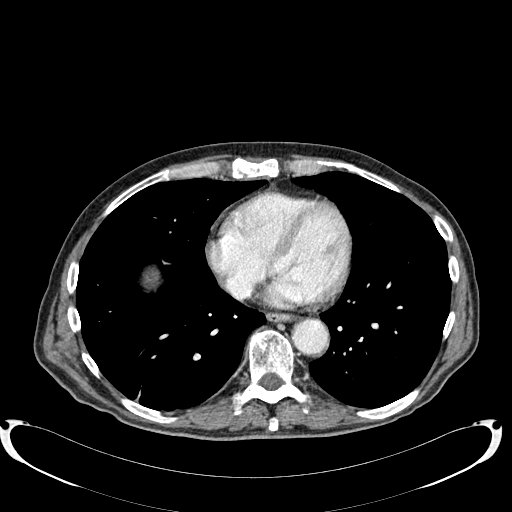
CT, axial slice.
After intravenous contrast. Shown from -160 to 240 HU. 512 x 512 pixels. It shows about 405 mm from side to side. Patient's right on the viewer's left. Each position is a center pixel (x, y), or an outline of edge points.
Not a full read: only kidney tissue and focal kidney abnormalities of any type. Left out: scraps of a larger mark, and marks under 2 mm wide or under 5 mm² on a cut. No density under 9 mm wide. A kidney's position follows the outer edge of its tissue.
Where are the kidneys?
No kidney is on this slice, which lies about 11 cm above the level of the kidney.
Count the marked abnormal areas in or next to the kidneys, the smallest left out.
None.